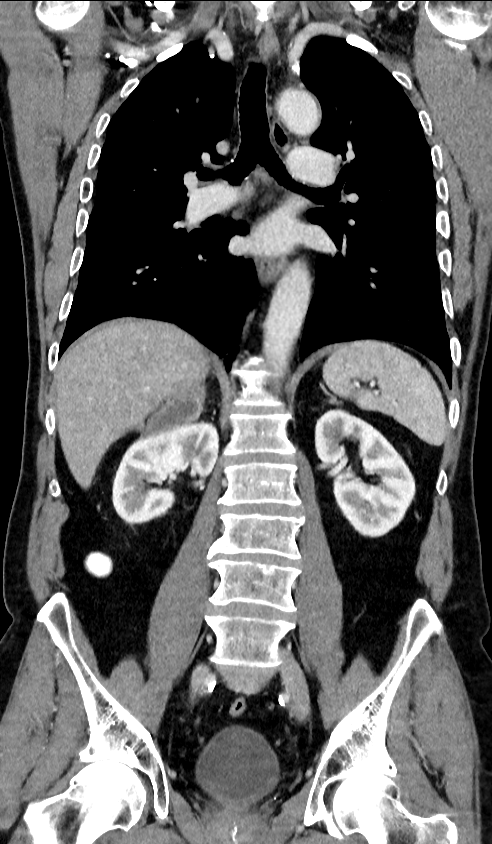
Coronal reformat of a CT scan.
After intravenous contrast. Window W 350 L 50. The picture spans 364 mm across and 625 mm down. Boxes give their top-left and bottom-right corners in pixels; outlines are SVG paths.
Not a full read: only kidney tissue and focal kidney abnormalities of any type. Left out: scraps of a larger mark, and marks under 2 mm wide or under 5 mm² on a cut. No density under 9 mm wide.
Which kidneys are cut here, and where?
Right kidney tissue: outline M195 423H205L211 425L216 430L218 435V455L211 472L206 476L194 474L192 472V465L190 463L185 467L172 472L165 479H145L142 484L146 491H149L156 487L169 489L173 492V504L165 514L158 518L150 520L145 523H128L118 513L113 504L112 499L113 482L115 480V475L128 449L133 444L154 434Z. Left kidney x1=313 y1=408 x2=417 y2=539.
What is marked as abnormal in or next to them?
59 mm mass next to the right kidney, outline M191 388H202L206 390L204 408L200 416L195 421L173 430L149 436H144V431L142 429L135 427L139 423L140 419L147 412L161 408L175 390Z; probably arising from the adrenal gland; about 50 HU inside, lower than the kidney tissue beside it (about 175 HU).
The left kidney shows no marked focal abnormality here.